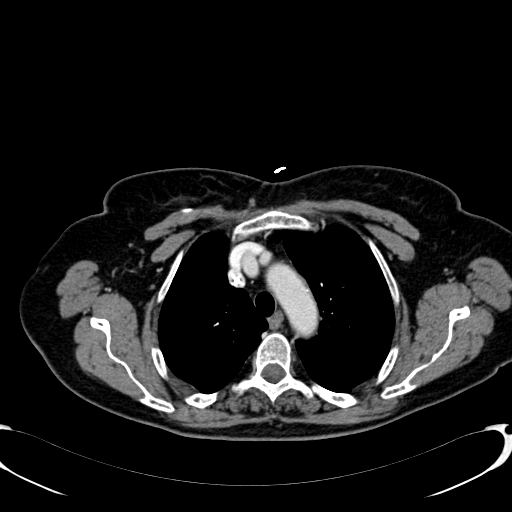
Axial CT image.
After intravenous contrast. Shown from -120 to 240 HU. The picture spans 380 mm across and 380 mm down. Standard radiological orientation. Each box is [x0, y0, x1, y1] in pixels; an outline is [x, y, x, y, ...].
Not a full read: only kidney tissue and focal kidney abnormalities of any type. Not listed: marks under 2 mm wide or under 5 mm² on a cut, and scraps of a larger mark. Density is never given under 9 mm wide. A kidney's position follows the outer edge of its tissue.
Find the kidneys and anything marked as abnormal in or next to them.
This slice is roughly 20 cm above the level of the kidneys and shows no kidney.